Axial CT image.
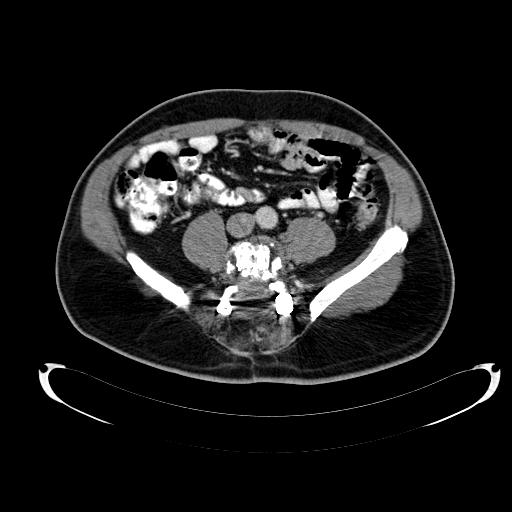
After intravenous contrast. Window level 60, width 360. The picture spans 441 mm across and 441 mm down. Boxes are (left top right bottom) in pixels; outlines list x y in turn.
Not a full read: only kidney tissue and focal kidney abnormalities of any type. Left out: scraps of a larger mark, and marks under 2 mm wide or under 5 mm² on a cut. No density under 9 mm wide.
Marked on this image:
No kidney is on this slice, which lies roughly 4 cm below the level of the kidneys.